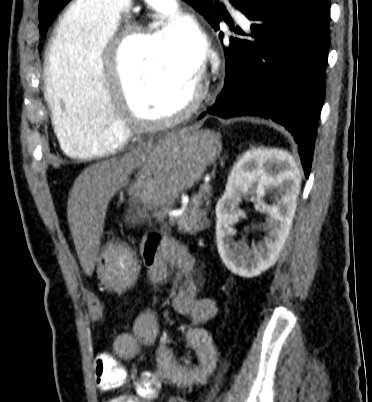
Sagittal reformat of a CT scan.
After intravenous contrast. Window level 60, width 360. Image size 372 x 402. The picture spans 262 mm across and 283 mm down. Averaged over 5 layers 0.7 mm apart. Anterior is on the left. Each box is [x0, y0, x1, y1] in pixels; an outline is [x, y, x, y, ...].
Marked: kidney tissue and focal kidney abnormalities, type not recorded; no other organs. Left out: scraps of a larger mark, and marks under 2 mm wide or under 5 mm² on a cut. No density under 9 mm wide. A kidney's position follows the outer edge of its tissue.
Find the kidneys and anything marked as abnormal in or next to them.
Left kidney [214, 146, 302, 280].
No focal abnormality is marked in the left kidney on this image.